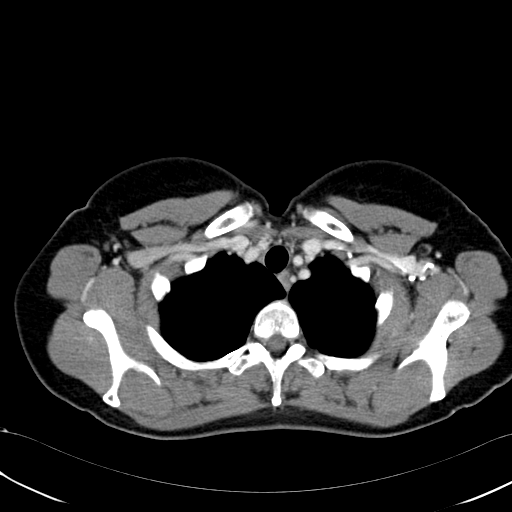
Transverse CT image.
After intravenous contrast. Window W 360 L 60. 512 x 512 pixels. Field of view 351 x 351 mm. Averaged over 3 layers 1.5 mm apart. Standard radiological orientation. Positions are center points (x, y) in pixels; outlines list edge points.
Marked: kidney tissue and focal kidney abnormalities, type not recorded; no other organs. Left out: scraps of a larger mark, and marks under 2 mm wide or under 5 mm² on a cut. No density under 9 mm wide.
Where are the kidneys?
The slice lies above the level of the kidneys, by roughly 21 cm; no kidney tissue is cut.
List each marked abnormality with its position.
None.